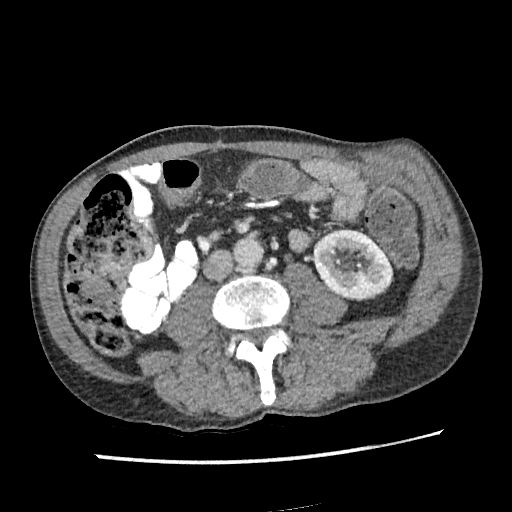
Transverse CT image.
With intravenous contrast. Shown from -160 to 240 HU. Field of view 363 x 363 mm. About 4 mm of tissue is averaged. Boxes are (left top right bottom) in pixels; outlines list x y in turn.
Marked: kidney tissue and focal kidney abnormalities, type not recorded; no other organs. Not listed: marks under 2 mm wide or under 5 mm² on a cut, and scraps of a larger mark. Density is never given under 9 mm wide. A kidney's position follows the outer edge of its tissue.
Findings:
The right kidney is not seen on this cut. The left renal parenchyma is at (312 228 394 302).
No focal abnormality is marked in the left kidney on this image.